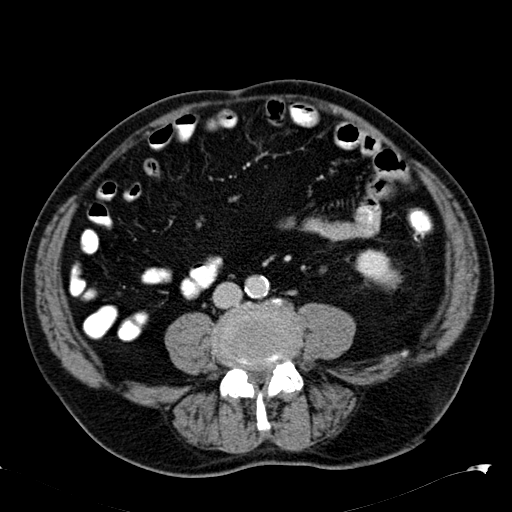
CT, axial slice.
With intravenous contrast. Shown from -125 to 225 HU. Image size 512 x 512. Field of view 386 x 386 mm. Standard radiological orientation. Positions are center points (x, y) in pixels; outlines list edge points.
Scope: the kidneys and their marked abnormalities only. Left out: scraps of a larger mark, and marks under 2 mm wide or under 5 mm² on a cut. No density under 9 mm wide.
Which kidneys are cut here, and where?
The right kidney is not seen on this cut. Left kidney tissue: outline (367, 249) (383, 252) (389, 257) (391, 267) (401, 275) (401, 283) (398, 285) (397, 288) (386, 288) (384, 285) (366, 279) (358, 271) (357, 268) (355, 267) (355, 264) (357, 263) (358, 256), cut through its lower pole.
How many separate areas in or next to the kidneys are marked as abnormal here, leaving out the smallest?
None.
The left kidney shows no marked focal lesion here.